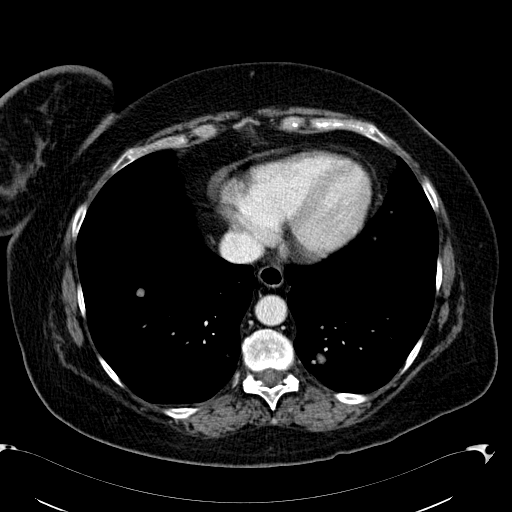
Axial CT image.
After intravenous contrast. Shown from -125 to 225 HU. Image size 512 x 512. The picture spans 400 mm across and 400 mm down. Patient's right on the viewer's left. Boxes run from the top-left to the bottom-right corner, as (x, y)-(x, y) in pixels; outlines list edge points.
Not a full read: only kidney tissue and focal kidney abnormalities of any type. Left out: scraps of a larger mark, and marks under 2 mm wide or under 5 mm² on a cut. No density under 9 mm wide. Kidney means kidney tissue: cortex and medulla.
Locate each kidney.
This slice is roughly 5 cm above the level of the kidneys and shows no kidney.
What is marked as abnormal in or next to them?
None.